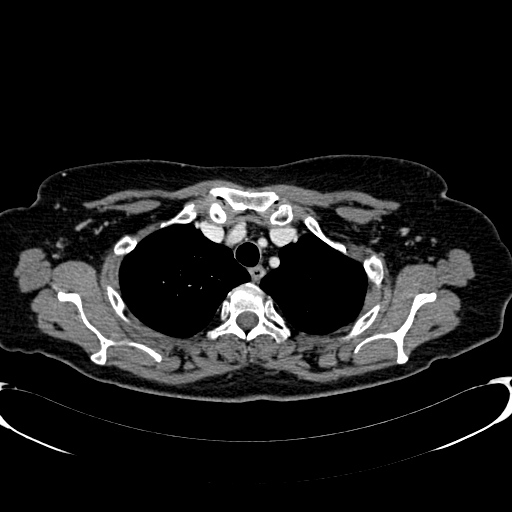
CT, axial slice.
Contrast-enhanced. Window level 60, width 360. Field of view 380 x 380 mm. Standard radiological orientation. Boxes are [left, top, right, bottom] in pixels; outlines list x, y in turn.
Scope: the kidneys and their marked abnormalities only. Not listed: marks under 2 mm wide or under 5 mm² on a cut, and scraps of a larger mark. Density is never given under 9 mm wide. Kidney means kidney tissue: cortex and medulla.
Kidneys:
The slice lies above the level of the kidney, by roughly 23 cm; no kidney tissue is cut.